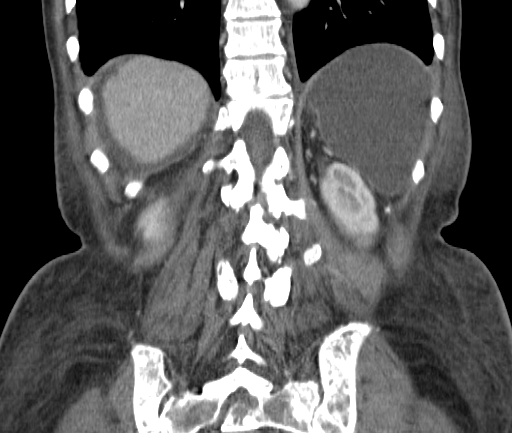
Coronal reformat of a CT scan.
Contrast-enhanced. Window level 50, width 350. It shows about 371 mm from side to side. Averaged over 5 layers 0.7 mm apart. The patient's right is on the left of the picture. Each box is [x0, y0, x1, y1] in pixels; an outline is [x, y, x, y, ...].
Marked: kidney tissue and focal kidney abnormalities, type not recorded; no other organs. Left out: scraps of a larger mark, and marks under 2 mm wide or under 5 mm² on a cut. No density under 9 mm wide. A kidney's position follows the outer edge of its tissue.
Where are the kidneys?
The right renal parenchyma is at [136, 204, 164, 243]. Left kidney [321, 162, 378, 240].
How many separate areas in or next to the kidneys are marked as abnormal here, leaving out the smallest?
None.
No focal abnormality is marked in either kidney on this image.